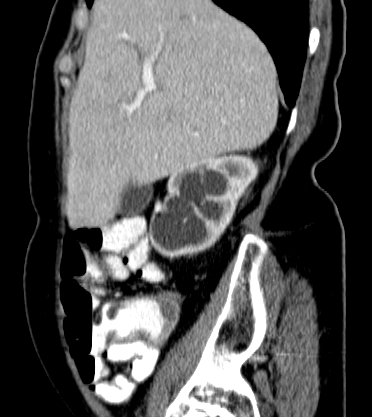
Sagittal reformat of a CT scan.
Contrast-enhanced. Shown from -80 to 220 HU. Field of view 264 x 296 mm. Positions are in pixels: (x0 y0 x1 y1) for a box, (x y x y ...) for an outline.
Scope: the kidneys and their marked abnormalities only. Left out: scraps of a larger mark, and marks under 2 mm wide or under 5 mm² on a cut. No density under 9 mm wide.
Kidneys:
Right kidney tissue: outline (232 155 247 156 251 158 257 166 257 170 255 177 252 180 245 196 241 200 236 209 237 213 233 215 227 229 213 245 206 248 203 252 188 254 177 258 167 258 160 255 159 251 151 244 151 237 154 237 156 241 168 248 179 248 185 245 197 245 201 242 201 238 204 235 206 229 205 221 215 220 220 211 217 207 218 201 216 199 207 199 207 195 219 195 225 191 226 187 226 183 220 171 215 170 206 176 199 176 195 174 186 178 178 194 168 196 167 187 171 176 175 171 185 165 189 165 197 161 204 161 215 157 220 158).